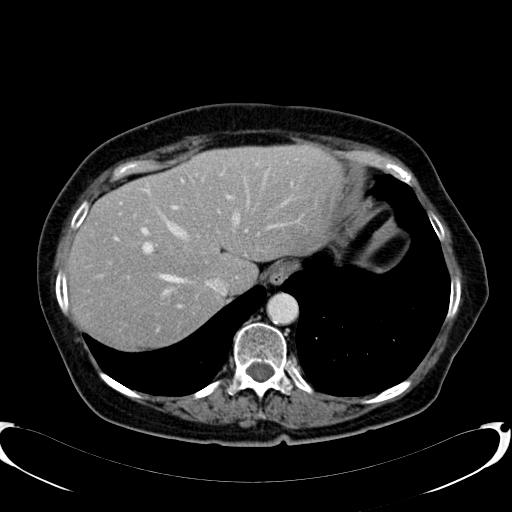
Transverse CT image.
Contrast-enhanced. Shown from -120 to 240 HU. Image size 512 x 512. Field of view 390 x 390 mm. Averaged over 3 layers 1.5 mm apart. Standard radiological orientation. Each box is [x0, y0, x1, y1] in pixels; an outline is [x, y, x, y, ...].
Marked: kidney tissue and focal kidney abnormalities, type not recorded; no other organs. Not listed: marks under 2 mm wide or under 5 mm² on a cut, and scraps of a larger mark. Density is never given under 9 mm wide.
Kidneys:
No kidney is on this slice, which lies roughly 3 cm above the level of the kidney.